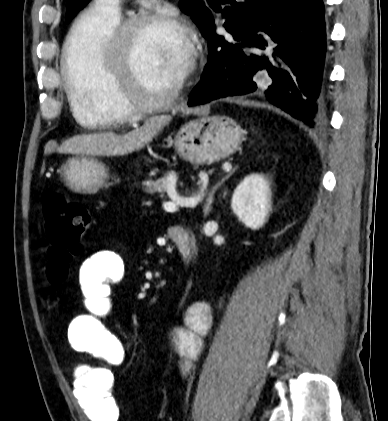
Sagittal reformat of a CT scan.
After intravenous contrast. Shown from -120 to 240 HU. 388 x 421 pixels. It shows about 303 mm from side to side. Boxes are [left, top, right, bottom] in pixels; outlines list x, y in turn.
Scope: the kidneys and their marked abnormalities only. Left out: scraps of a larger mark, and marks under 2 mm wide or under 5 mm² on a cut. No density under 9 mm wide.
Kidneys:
Left kidney [229, 172, 272, 231].
The left kidney shows no marked abnormality here.